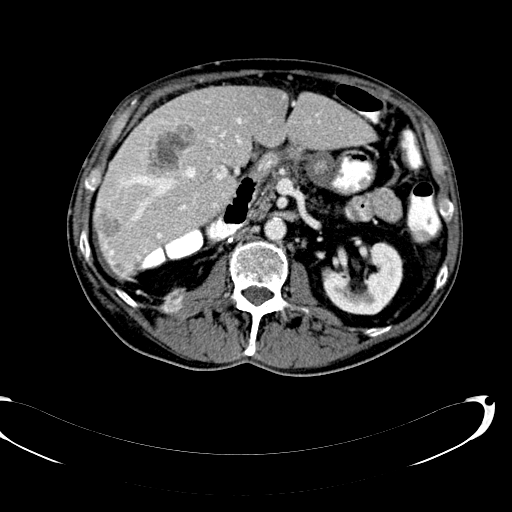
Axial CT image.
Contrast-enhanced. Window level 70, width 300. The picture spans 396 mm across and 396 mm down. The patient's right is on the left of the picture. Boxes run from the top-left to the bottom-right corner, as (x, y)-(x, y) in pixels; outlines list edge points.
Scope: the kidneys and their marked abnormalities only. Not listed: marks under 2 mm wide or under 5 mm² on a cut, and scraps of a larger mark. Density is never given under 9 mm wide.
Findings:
There is no right kidney. Left kidney tissue: outline (380, 242) (387, 243) (391, 247) (393, 247) (398, 252) (402, 260) (402, 281) (396, 295) (379, 313) (357, 314) (345, 312) (344, 310) (340, 309) (338, 306) (332, 303) (330, 298) (328, 297) (325, 287) (323, 286) (323, 282) (325, 281) (325, 276) (323, 275) (323, 272) (326, 269) (330, 269) (332, 272) (339, 273) (343, 275) (346, 279) (349, 279) (350, 287) (354, 291) (364, 291) (366, 289) (367, 279) (370, 277) (371, 274) (377, 273) (379, 270) (372, 264) (371, 247) (375, 243), at the level of its interpolar region.
No focal abnormality is marked in the left kidney on this image.